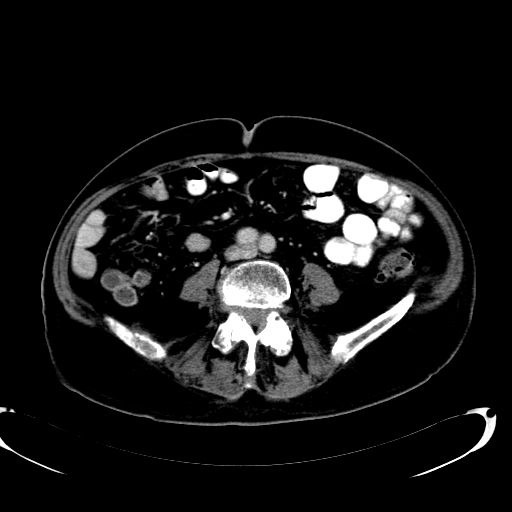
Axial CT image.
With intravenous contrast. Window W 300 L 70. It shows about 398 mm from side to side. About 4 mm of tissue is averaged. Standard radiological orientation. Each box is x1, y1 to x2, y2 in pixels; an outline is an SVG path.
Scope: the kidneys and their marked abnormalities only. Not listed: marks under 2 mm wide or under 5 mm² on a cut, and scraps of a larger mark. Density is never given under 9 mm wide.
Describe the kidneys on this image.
The slice lies below the level of the kidneys, by roughly 4 cm; no kidney tissue is cut.